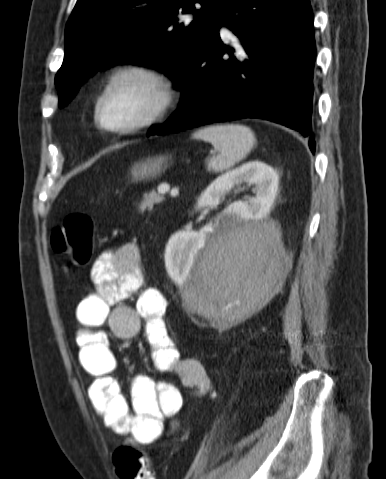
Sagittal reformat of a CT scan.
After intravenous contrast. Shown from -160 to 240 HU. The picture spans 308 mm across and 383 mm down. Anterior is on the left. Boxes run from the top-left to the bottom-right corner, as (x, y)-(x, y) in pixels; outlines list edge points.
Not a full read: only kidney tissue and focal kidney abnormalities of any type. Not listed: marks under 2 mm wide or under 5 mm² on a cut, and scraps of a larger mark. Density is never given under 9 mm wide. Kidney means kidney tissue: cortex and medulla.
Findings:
Left kidney tissue: in two parts, outline (206, 224) (212, 225) (214, 230) (211, 233) (204, 234) (206, 235) (204, 238) (205, 242) (203, 244) (202, 249) (197, 252) (194, 257) (196, 261) (194, 262) (193, 269) (189, 272) (190, 276) (184, 281) (182, 285) (183, 287) (177, 287) (168, 275) (164, 262) (165, 248) (167, 243) (172, 235) (180, 230) (194, 229) (198, 232) (200, 228) and outline (254, 160) (267, 163) (271, 167) (275, 168) (279, 174) (279, 186) (276, 196) (276, 204) (271, 214) (263, 218) (247, 218) (235, 212) (223, 212) (235, 202) (251, 198) (254, 196) (254, 187) (245, 182) (240, 184) (236, 188) (233, 188) (232, 191) (226, 195) (216, 207) (201, 209) (197, 206) (199, 198) (205, 192) (210, 183) (216, 178) (227, 171).
101 x 77 mm focal abnormality of the left kidney, outline (223, 212) (237, 212) (242, 216) (248, 218) (262, 218) (270, 214) (277, 222) (279, 228) (279, 237) (287, 249) (291, 263) (288, 268) (288, 276) (285, 278) (286, 281) (260, 310) (251, 314) (249, 317) (237, 323) (229, 329) (220, 331) (213, 327) (210, 323) (206, 324) (209, 321) (207, 319) (199, 317) (189, 312) (178, 288) (183, 286) (183, 281) (190, 274) (189, 271) (192, 269) (194, 261) (196, 259) (194, 257) (196, 252) (202, 248) (203, 243) (205, 241) (204, 233) (210, 233) (213, 230) (213, 227) (211, 225) (207, 225) (206, 222); about 55 HU inside, hypodense to the adjacent parenchyma (125 HU).